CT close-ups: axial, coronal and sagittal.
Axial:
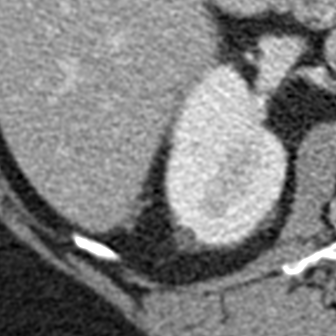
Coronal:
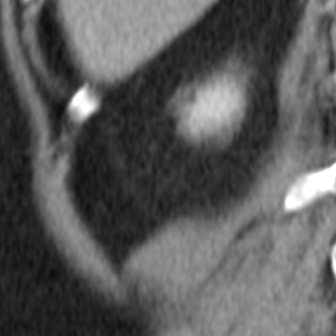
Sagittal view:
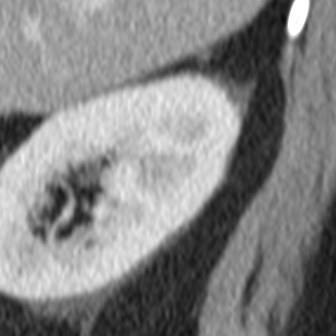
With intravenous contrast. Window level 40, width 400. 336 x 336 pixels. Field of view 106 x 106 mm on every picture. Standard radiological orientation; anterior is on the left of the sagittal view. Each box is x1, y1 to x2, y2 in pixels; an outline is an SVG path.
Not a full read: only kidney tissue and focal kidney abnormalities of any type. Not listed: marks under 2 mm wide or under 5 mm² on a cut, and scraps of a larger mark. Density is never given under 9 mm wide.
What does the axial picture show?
The right renal parenchyma is at x1=164 y1=63 x2=289 y2=250.
The right kidney has a focal lesion of 10 x 8 mm, posterior part, at x1=170 y1=223 x2=200 y2=255.
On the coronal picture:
Right kidney x1=182 y1=80 x2=244 y2=134.
- The right kidney has a focal lesion of 11 x 8 mm, at x1=168 y1=79 x2=202 y2=109.
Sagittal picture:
The right renal parenchyma is at x1=0 y1=72 x2=243 y2=311.
10 x 8 mm focal lesion of the right kidney, posterior part, at x1=224 y1=78 x2=256 y2=109.
The focal lesion at x1=170 y1=223 x2=200 y2=255 (axial), x1=168 y1=79 x2=202 y2=109 (coronal) and x1=224 y1=78 x2=256 y2=109 (sagittal) is one and the same: right kidney, 9 mm wide, 9 mm deep and 9 mm tall on these cuts.